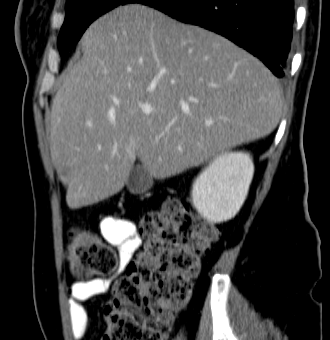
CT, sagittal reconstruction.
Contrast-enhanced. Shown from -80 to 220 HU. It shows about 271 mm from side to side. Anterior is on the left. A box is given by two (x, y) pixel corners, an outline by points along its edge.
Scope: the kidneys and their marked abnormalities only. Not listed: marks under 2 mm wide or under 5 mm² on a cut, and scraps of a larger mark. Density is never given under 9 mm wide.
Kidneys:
The right renal parenchyma is at (190, 150)-(255, 224).
No focal abnormality is recorded in the right kidney on this cut.